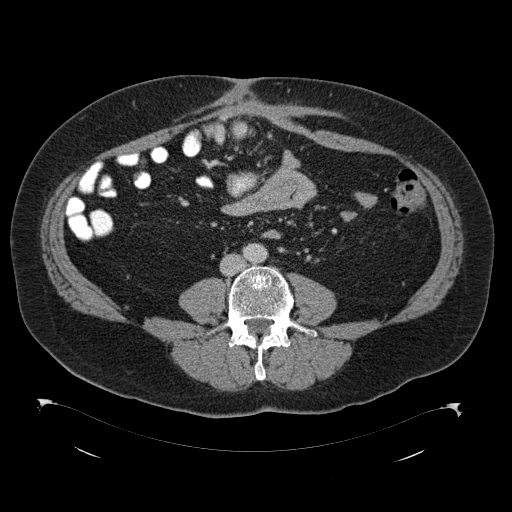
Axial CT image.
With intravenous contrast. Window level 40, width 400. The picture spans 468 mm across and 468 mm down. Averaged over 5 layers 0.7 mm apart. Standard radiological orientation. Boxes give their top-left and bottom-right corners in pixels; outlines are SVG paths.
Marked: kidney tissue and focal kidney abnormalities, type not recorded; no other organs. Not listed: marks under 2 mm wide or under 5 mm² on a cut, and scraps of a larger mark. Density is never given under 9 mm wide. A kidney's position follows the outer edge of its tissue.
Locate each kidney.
The slice lies below the level of the kidneys, by less than 3 cm; no kidney tissue is cut.
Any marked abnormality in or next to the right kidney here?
No.
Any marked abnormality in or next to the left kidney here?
No.